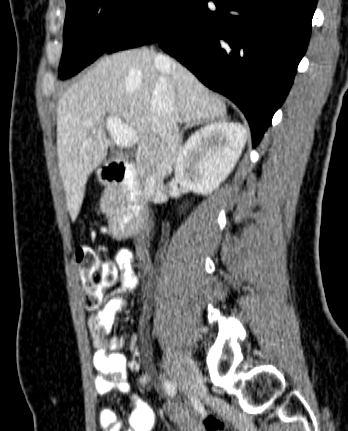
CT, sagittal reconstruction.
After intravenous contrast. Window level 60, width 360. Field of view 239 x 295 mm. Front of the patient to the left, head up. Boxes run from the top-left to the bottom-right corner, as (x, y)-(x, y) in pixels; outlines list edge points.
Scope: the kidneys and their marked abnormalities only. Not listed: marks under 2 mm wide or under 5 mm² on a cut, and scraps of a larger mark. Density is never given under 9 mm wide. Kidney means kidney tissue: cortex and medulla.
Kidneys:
Right kidney tissue: outline (216, 120) (230, 120) (234, 123) (240, 123) (247, 132) (243, 147) (244, 151) (228, 177) (218, 188) (218, 190) (209, 195) (196, 195) (189, 190) (181, 188) (180, 185) (175, 181) (178, 155) (184, 144) (196, 131) (201, 127) (209, 123) (212, 123).
No focal abnormality is recorded in the right kidney on this cut.